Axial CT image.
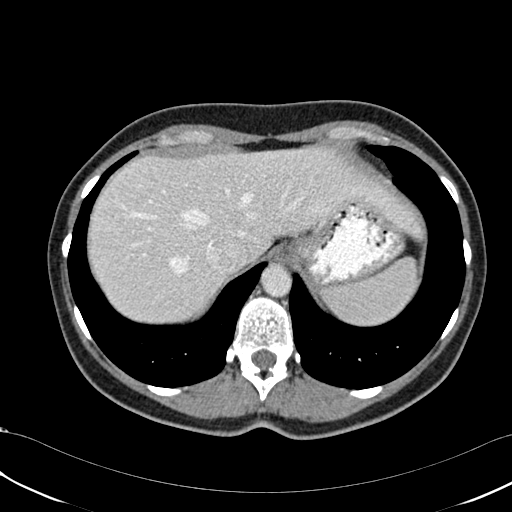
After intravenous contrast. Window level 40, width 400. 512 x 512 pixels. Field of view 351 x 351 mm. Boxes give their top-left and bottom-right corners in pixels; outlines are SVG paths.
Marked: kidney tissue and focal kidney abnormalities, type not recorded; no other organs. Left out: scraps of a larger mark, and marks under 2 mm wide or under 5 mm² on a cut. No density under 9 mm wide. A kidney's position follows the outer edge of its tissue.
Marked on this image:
No kidney is on this slice, which lies less than 3 cm above the level of the kidneys.